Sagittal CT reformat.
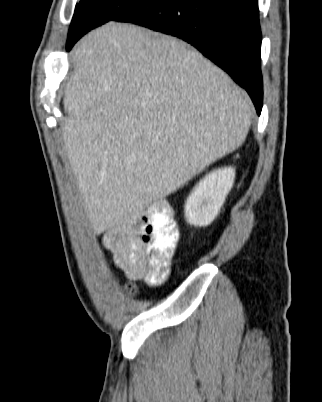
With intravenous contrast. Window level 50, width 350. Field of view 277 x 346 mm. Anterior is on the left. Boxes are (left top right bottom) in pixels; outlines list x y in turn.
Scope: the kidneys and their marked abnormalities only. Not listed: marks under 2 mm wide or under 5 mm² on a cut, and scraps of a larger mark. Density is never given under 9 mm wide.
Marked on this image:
Right kidney tissue: outline (226 167 233 169 234 179 232 188 227 194 223 204 216 213 211 223 208 223 205 226 192 226 188 221 189 195 198 183 206 176 213 171 218 171).